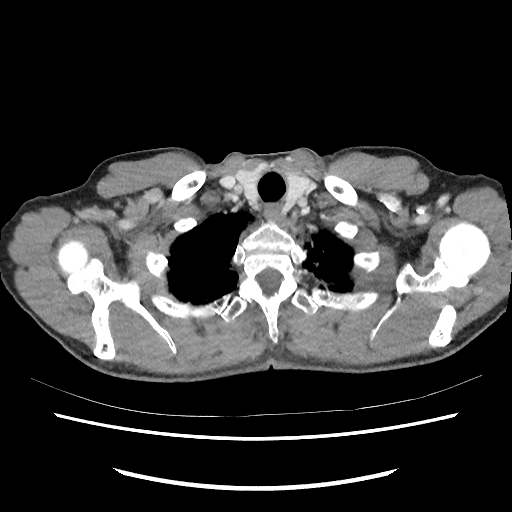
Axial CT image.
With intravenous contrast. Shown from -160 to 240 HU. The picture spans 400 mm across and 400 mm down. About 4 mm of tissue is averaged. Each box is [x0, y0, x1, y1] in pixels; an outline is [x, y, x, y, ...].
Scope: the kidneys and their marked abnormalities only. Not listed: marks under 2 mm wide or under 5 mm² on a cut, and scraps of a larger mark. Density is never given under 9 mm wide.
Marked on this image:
The slice lies above the level of the kidneys, by about 26 cm; no kidney tissue is cut.